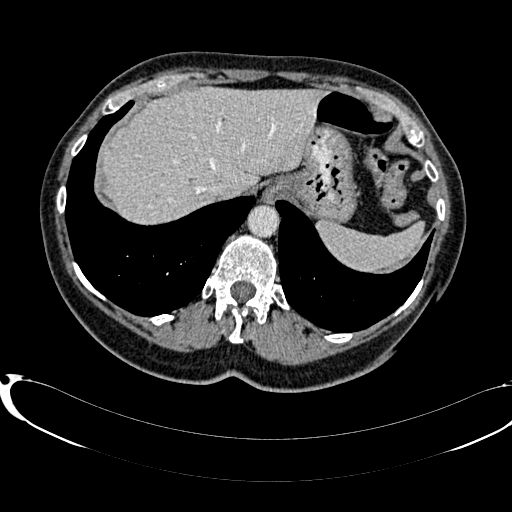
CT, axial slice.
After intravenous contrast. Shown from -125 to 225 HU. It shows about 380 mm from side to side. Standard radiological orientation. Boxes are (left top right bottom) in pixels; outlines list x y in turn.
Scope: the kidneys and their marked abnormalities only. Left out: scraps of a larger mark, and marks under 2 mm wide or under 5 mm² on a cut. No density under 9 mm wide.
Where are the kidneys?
No kidney is on this slice, which lies roughly 4 cm above the level of the kidneys.
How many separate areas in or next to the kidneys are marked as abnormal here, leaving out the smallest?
None.